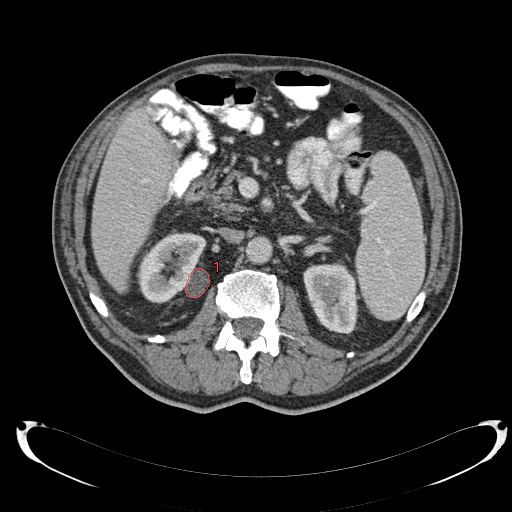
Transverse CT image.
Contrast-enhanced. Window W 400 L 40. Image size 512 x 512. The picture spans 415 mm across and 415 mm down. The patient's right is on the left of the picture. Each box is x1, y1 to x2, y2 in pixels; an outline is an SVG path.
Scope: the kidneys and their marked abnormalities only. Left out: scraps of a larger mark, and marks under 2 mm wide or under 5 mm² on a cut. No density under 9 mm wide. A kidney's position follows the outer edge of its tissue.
Right kidney tissue: outline M186 233L196 234L193 235L200 237L204 241L206 240V247L202 259L192 274L188 283L180 292L170 299L163 301L162 303L150 301V299L145 295L141 286V261L151 247L160 239L172 234Z. Left kidney tissue: outline M334 264L343 265L352 274L355 281L357 322L355 323V328L353 331L345 334L331 331L330 329L324 327L318 320L316 313L313 310L312 304L308 299L305 280L303 279V273L311 266Z, at the level of its upper third.
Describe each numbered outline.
1. The right kidney has a focal lesion of 2.3 x 1.6 cm, posteromedial part, about 15 HU inside, close to water in density.